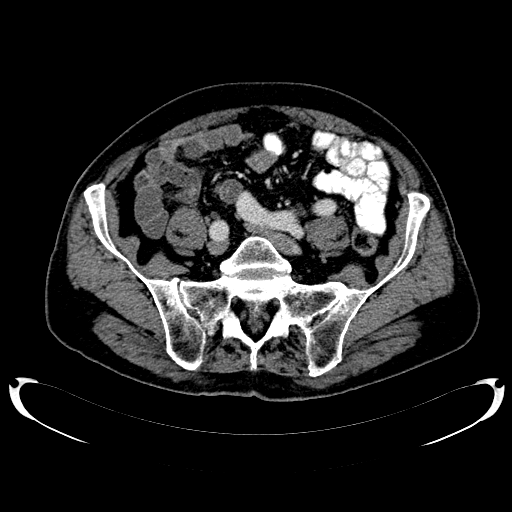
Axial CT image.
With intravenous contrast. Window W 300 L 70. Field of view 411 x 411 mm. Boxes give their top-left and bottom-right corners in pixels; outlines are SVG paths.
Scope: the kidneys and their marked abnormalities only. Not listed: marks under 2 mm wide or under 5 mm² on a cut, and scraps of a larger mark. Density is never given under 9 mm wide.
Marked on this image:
This slice is roughly 5 cm below the level of the kidneys and shows no kidney.